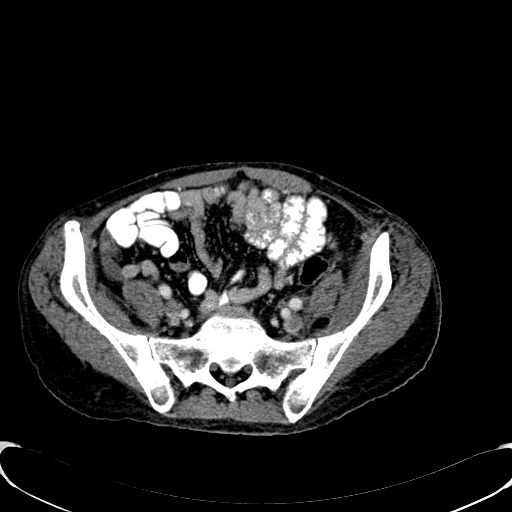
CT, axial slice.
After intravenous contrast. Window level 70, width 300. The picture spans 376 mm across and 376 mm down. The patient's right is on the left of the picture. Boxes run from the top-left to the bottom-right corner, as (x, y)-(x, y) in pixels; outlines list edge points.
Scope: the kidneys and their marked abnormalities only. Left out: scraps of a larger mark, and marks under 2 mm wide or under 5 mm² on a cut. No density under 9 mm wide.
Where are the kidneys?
The slice lies below the level of the kidneys, by roughly 8 cm; no kidney tissue is cut.
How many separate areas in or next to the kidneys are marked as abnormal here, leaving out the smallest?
None.